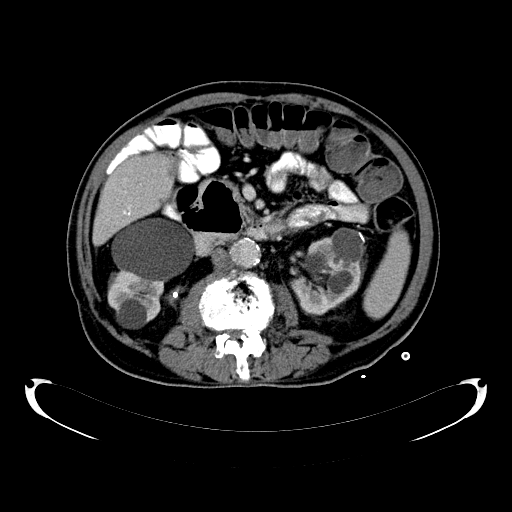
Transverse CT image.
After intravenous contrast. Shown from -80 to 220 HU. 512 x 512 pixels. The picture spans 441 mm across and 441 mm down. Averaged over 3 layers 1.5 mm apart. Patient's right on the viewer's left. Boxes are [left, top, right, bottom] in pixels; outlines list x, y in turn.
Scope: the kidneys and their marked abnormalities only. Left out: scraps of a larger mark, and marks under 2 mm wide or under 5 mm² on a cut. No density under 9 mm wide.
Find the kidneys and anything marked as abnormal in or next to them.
Right kidney tissue: outline [120, 270, 127, 271, 144, 279, 165, 280, 163, 285, 163, 293, 160, 297, 159, 312, 149, 322, 146, 321, 147, 311, 145, 307, 142, 304, 140, 304, 140, 301, 138, 299, 126, 298, 120, 305, 118, 313, 109, 305, 108, 291, 116, 283, 118, 272]. Left kidney tissue: outline [331, 236, 332, 246, 335, 256, 333, 259, 336, 264, 341, 262, 341, 265, 344, 267, 361, 260, 361, 284, 358, 288, 357, 293, 356, 292, 351, 298, 331, 311, 325, 314, 318, 315, 308, 314, 308, 312, 300, 307, 298, 298, 292, 293, 290, 289, 290, 283, 293, 280, 302, 278, 307, 284, 314, 289, 324, 291, 329, 288, 332, 292, 336, 294, 342, 293, 353, 281, 353, 277, 346, 269, 341, 270, 331, 279, 328, 279, 329, 271, 321, 270, 326, 261, 326, 257, 322, 253, 317, 252, 307, 257, 310, 245, 313, 241, 323, 237], at the level of its mid portion.
- Lesion of the right kidney, 1.8 x 0.8 cm, at [106, 270, 119, 292].
- 7.2 x 5.5 cm lesion of the right kidney, outline [159, 217, 179, 225, 185, 229, 192, 237, 194, 242, 194, 255, 189, 266, 183, 273, 169, 280, 143, 279, 126, 271, 120, 270, 115, 265, 111, 255, 111, 247, 114, 238, 123, 229, 135, 222]; average density 15 HU, near water density.
- The right kidney has a lesion of 2.9 x 2.7 cm, posterior part, at [115, 297, 148, 331]; average density 10 HU, near water density, lower than the kidney tissue beside it (about 85 HU).
- The left kidney has a lesion of 1.9 x 1.5 cm, anteromedial part, at [306, 251, 327, 274]; average density 10 HU, close to water in density.
- Lesion of the left kidney, 2.3 x 1.7 cm, at [327, 268, 354, 295]; attenuation near 5 HU, close to water in density.
- The left kidney has a lesion of 3.4 x 2.9 cm, anterolateral part, at [331, 226, 366, 268]; average density 20 HU, close to water in density.